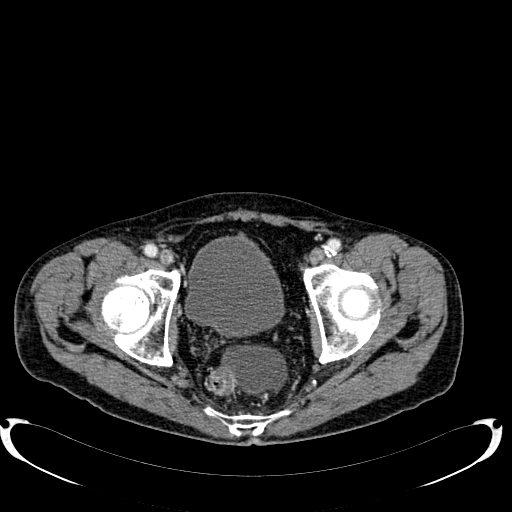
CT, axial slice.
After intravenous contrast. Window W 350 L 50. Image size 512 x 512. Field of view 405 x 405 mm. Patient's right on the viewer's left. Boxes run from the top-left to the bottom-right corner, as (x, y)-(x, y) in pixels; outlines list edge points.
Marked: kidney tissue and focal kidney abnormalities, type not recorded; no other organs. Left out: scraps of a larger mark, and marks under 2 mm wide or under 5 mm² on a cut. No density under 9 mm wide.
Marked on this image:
This slice is about 14 cm below the level of the kidney and shows no kidney.